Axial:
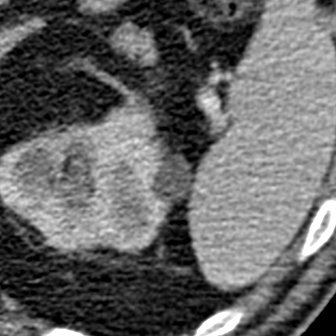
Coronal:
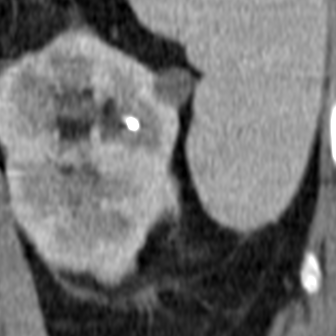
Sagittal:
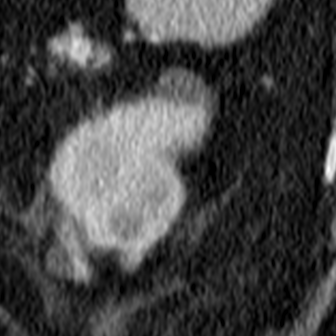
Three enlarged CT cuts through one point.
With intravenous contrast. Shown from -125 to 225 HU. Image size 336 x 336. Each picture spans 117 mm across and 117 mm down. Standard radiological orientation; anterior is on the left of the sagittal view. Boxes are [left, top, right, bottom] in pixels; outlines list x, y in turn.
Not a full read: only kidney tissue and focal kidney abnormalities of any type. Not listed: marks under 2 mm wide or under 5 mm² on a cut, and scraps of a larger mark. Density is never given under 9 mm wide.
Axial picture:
Left kidney tissue: outline [131, 107, 146, 107, 152, 112, 158, 123, 158, 137, 156, 142, 162, 155, 169, 159, 158, 171, 154, 185, 160, 197, 164, 199, 175, 198, 176, 201, 165, 211, 160, 229, 156, 233, 154, 239, 147, 246, 137, 251, 121, 251, 107, 244, 100, 244, 89, 249, 69, 249, 67, 251, 59, 251, 53, 248, 45, 240, 42, 233, 36, 229, 30, 221, 23, 218, 15, 210, 9, 206, 5, 206, 0, 201, 0, 161, 7, 152, 37, 135, 64, 133, 72, 130, 60, 127, 84, 127, 89, 124, 97, 124, 113, 112, 129, 109], cut through its upper third.
15 x 11 mm focal abnormality of the left kidney, lateral part, at [152, 157, 188, 201]; average density 15 HU, close to water in density.
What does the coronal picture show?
Left kidney tissue: outline [77, 27, 89, 29, 116, 50, 131, 56, 138, 63, 143, 64, 150, 72, 159, 73, 154, 91, 166, 105, 177, 108, 179, 117, 179, 130, 171, 160, 171, 169, 177, 194, 177, 204, 169, 217, 157, 221, 150, 229, 137, 256, 133, 272, 119, 280, 99, 279, 68, 267, 51, 265, 47, 261, 42, 251, 34, 243, 15, 215, 9, 193, 6, 161, 0, 144, 0, 76, 6, 65, 15, 63, 24, 56, 37, 53, 59, 34].
- The left kidney has a focal abnormality of 14 x 12 mm, lateral upper third, at [152, 66, 191, 109].
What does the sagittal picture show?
Left kidney tissue: outline [198, 75, 203, 78, 208, 100, 205, 105, 205, 109, 208, 112, 208, 130, 207, 135, 201, 137, 188, 147, 178, 160, 178, 169, 181, 175, 184, 196, 180, 212, 173, 226, 162, 236, 162, 239, 151, 254, 138, 265, 129, 267, 114, 255, 96, 254, 90, 259, 91, 276, 88, 279, 78, 279, 74, 277, 71, 274, 71, 261, 67, 256, 67, 251, 58, 243, 60, 225, 58, 208, 56, 205, 56, 174, 53, 163, 64, 139, 77, 125, 101, 117, 114, 106, 122, 102, 136, 99, 150, 99, 156, 94, 162, 94, 176, 106, 198, 107, 201, 104, 199, 102, 200, 90, 196, 77].
Focal abnormality of the left kidney, anterior lower third, 11 x 8 mm, at [46, 247, 73, 281].
The left kidney has a focal abnormality of 17 x 13 mm, upper third, at [155, 65, 202, 109].
The focal abnormality at [152, 157, 188, 201] (axial), [152, 66, 191, 109] (coronal) and [155, 65, 202, 109] (sagittal) is one and the same: left kidney, lateral upper third, 12 mm wide, 15 mm deep and 14 mm tall on these cuts.